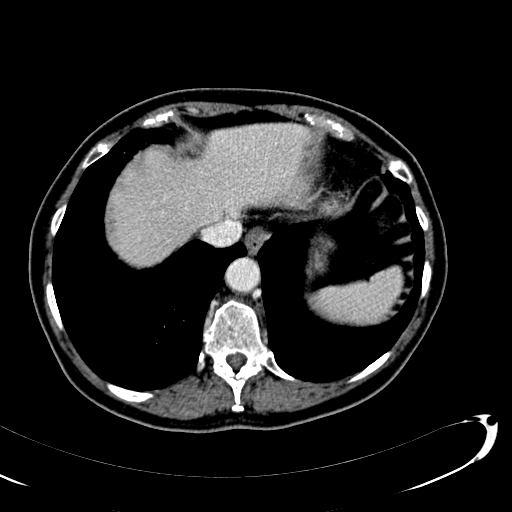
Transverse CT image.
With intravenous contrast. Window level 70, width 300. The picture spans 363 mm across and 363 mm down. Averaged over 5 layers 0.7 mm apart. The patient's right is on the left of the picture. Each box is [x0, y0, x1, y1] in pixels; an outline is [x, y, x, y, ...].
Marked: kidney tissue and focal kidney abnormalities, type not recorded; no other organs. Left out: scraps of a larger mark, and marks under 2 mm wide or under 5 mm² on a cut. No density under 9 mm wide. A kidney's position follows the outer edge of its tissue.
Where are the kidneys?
The slice lies above the level of the kidneys, by roughly 4 cm; no kidney tissue is cut.
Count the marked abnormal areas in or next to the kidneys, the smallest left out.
None.